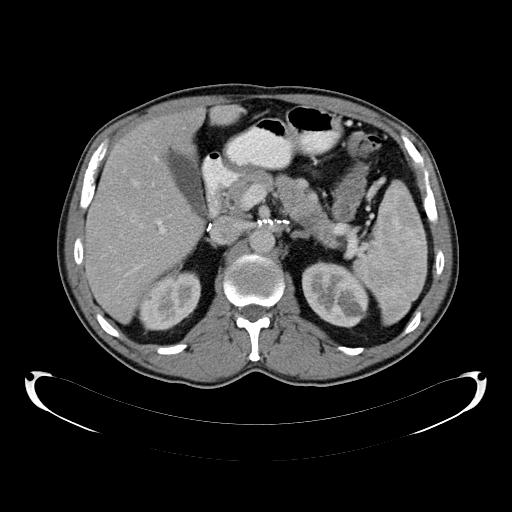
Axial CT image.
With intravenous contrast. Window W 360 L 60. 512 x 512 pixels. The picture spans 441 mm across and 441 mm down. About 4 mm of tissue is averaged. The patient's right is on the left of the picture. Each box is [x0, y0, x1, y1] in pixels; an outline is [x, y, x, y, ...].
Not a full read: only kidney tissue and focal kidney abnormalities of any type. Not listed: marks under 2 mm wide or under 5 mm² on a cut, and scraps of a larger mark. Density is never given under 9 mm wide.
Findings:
Right kidney [138, 271, 203, 332], at the level of its upper pole. Left kidney tissue: [300, 260, 370, 329], cut through its upper pole.
[{"finding": "focal lesion", "kidney": "right", "notes": "only its edge is cut here", "location": "[167, 268, 180, 281]"}]